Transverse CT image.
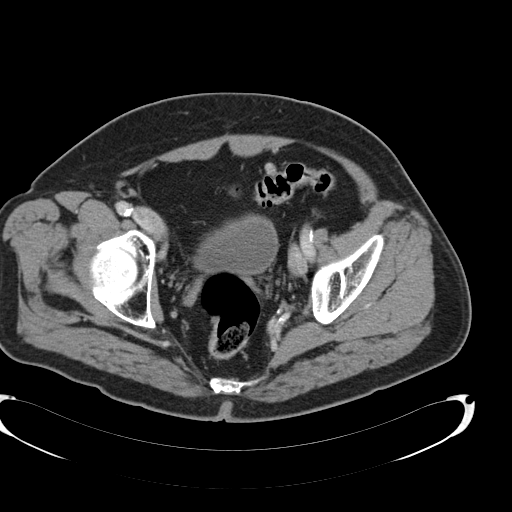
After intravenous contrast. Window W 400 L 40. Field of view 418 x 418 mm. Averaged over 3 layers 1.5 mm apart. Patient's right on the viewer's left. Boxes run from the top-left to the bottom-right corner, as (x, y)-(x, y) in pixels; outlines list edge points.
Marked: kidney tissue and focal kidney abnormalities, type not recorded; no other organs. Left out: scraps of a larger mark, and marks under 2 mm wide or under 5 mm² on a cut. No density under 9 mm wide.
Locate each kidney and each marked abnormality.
No kidney is on this slice, which lies about 12 cm below the level of the kidneys.